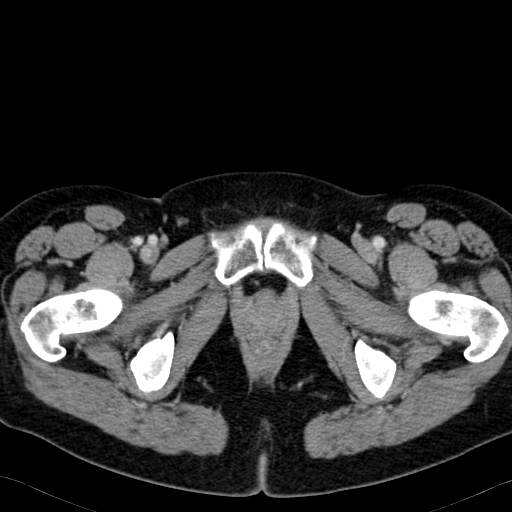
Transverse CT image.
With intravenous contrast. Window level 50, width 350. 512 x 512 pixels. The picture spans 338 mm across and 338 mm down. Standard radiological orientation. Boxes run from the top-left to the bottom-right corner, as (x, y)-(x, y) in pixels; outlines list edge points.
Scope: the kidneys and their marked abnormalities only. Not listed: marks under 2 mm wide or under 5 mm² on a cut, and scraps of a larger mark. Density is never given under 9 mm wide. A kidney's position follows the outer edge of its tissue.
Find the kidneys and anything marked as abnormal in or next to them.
This slice is roughly 19 cm below the level of the kidneys and shows no kidney.